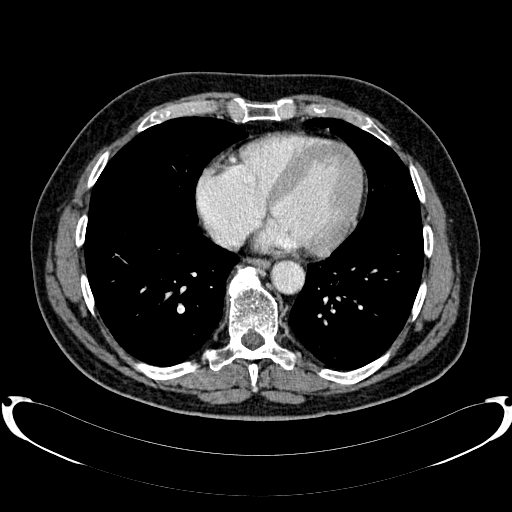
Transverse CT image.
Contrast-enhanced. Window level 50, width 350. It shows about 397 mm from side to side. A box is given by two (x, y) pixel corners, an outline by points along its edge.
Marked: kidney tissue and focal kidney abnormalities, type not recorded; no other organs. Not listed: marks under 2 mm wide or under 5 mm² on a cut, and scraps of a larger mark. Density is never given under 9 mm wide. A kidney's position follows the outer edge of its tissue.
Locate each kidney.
The slice lies above the level of the kidneys, by about 10 cm; no kidney tissue is cut.
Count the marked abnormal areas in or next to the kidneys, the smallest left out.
None.